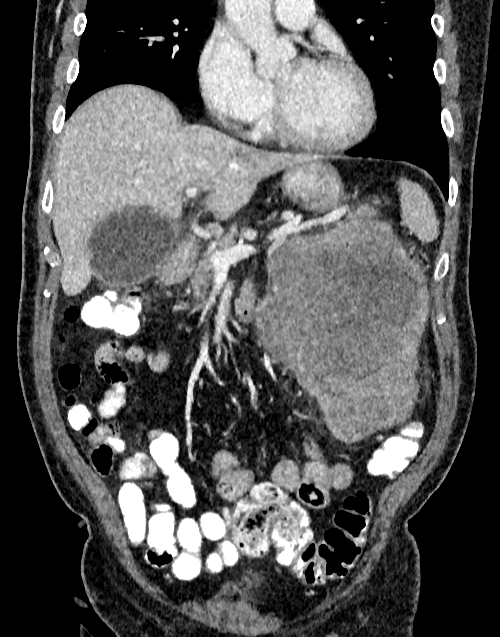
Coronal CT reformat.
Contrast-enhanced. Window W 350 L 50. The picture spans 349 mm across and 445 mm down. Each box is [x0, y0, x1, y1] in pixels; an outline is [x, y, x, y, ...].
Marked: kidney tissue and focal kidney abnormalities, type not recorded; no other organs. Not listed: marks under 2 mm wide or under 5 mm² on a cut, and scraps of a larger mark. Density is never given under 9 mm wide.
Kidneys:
The right kidney is not seen on this cut. On the left, this cut meets only the focal abnormality; it joins the kidney tissue on other slices.
| Finding | Site and notes | Size | Density | Location |
|---|---|---|---|---|
| focal abnormality, left kidney | - | 157 x 121 mm | about 55 HU inside | outline [354, 219, 381, 219, 387, 221, 394, 237, 400, 243, 403, 244, 406, 250, 412, 254, 420, 265, 421, 282, 424, 287, 423, 296, 427, 298, 427, 306, 424, 312, 424, 322, 418, 354, 418, 391, 413, 407, 409, 414, 410, 417, 393, 427, 373, 432, 357, 440, 342, 441, 328, 429, 325, 422, 323, 410, 319, 404, 304, 389, 302, 385, 293, 376, 292, 373, 285, 372, 281, 365, 264, 350, 262, 333, 255, 322, 255, 315, 256, 311, 259, 309, 258, 306, 263, 302, 266, 297, 265, 287, 269, 262, 273, 252, 277, 248, 300, 237, 320, 235, 335, 227, 339, 222, 346, 222] |